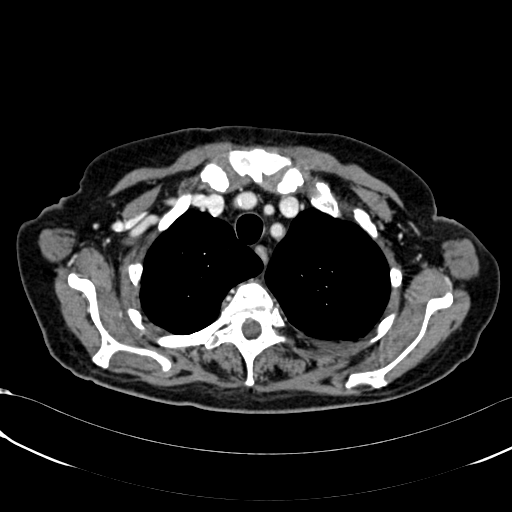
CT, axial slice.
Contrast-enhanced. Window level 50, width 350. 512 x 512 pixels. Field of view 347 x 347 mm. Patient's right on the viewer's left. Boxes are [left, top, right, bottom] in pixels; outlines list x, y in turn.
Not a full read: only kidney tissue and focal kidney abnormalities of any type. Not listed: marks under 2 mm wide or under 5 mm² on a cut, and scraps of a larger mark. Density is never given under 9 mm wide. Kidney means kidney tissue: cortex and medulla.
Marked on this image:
This slice is about 19 cm above the level of the kidneys and shows no kidney.